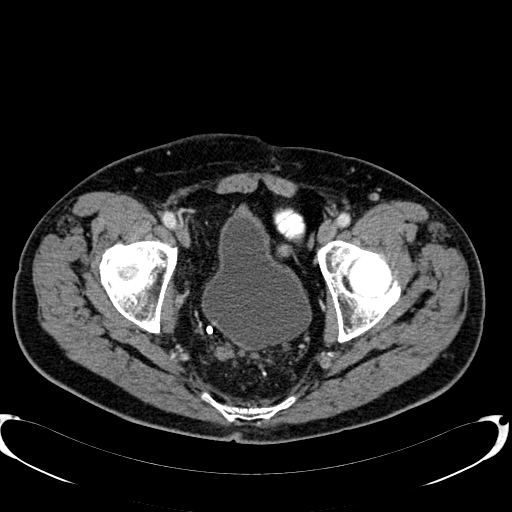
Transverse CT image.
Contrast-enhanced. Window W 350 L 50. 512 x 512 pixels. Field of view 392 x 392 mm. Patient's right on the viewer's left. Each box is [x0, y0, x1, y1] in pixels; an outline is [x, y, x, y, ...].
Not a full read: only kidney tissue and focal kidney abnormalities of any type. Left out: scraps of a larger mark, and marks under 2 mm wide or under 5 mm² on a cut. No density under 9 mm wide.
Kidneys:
The slice lies below the level of the kidneys, by about 12 cm; no kidney tissue is cut.